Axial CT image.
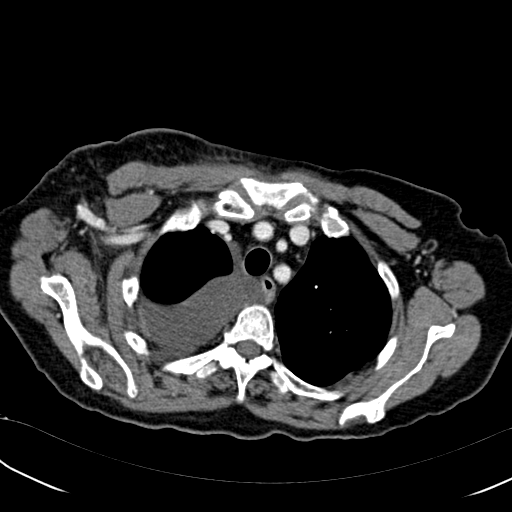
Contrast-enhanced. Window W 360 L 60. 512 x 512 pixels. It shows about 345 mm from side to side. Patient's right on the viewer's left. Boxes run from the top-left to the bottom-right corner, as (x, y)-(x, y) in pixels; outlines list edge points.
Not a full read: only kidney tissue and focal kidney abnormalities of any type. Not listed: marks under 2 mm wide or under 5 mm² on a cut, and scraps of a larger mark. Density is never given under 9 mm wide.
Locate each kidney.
This slice is roughly 21 cm above the level of the kidney and shows no kidney.
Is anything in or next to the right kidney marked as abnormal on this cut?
No.
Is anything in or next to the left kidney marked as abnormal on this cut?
No.